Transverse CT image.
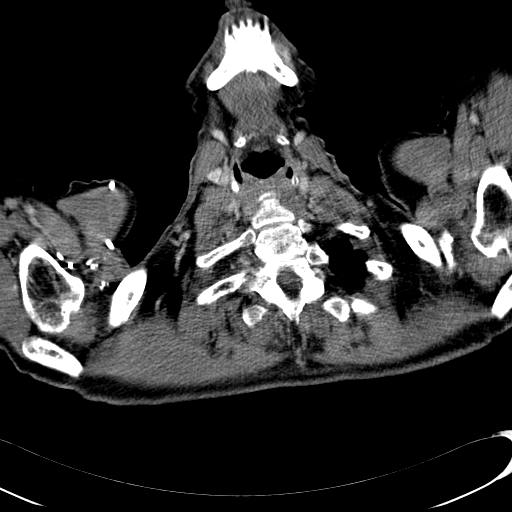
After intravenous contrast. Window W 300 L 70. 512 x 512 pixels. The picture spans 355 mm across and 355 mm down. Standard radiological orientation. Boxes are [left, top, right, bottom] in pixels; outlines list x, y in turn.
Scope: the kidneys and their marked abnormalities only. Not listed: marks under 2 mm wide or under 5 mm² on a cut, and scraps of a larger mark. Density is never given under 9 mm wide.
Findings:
This slice is about 26 cm above the level of the kidneys and shows no kidney.